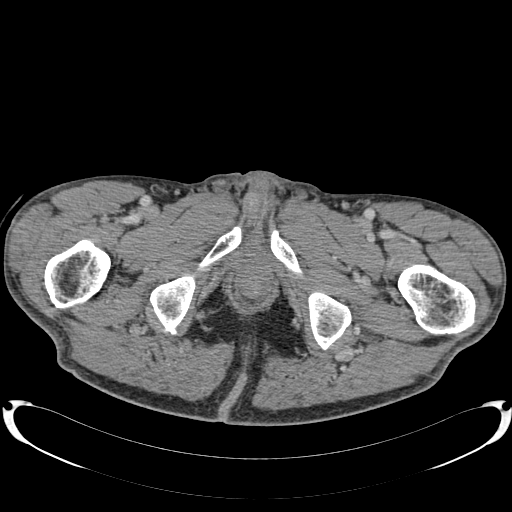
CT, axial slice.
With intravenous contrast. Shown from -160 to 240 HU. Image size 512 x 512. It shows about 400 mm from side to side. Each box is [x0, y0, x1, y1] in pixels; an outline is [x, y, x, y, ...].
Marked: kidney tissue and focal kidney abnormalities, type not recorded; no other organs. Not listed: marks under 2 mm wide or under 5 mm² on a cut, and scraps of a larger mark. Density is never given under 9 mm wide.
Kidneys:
The slice lies below the level of the kidneys, by about 20 cm; no kidney tissue is cut.